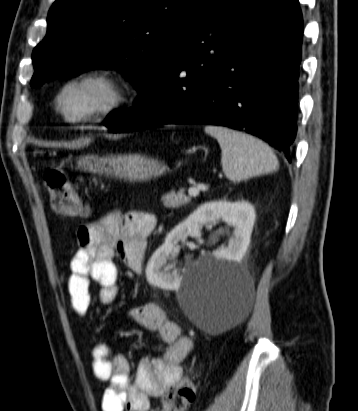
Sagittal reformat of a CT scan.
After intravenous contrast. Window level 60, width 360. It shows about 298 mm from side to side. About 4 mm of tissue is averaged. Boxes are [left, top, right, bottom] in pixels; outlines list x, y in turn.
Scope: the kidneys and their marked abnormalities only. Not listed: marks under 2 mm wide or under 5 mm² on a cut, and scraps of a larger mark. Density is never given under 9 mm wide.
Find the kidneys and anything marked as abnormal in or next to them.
Left kidney tissue: outline [216, 201, 247, 201, 253, 204, 255, 209, 255, 220, 253, 224, 250, 243, 244, 255, 242, 263, 232, 260, 217, 260, 212, 256, 212, 251, 220, 250, 226, 245, 233, 232, 233, 229, 230, 225, 225, 221, 219, 219, 205, 225, 199, 236, 188, 237, 182, 240, 168, 257, 168, 262, 171, 268, 176, 268, 179, 271, 185, 269, 178, 288, 178, 295, 169, 290, 157, 287, 150, 283, 146, 279, 146, 267, 151, 256, 163, 243, 167, 235, 175, 226, 182, 222, 199, 205, 204, 204, 206, 202].
73 by 70 mm abnormality of the left kidney, outline [205, 253, 212, 253, 211, 254, 218, 260, 233, 260, 239, 263, 241, 263, 244, 256, 248, 256, 246, 264, 250, 267, 251, 271, 255, 275, 255, 301, 254, 308, 251, 314, 246, 321, 222, 335, 208, 335, 199, 330, 180, 309, 177, 299, 178, 287, 180, 284, 182, 274, 186, 268, 186, 262, 184, 261, 185, 258, 192, 257, 197, 259, 199, 256]; mean about 5 HU, close to water in density.